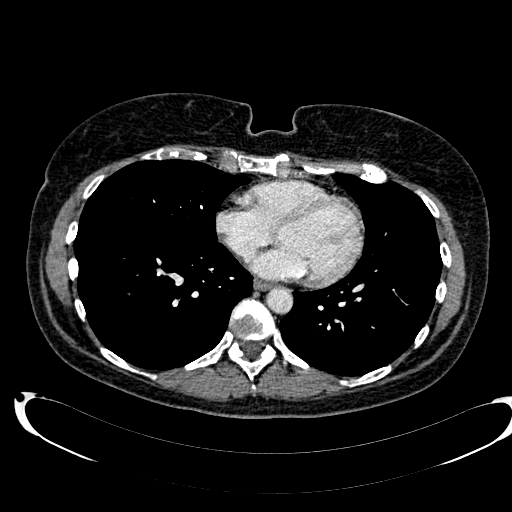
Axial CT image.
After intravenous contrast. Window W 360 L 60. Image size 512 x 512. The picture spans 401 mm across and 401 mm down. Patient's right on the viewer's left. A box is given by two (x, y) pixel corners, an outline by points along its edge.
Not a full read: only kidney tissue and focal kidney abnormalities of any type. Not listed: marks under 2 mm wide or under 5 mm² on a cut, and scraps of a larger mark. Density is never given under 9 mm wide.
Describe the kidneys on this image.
The slice lies above the level of the kidneys, by roughly 10 cm; no kidney tissue is cut.